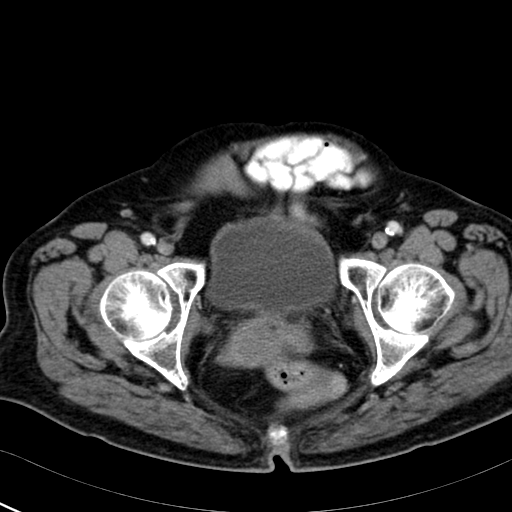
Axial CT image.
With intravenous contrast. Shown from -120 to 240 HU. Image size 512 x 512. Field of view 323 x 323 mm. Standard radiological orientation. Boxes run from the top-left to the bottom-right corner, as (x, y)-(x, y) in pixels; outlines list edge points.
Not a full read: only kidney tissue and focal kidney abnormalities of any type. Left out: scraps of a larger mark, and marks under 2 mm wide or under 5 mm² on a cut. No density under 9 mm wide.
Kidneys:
The slice lies below the level of the kidneys, by about 16 cm; no kidney tissue is cut.